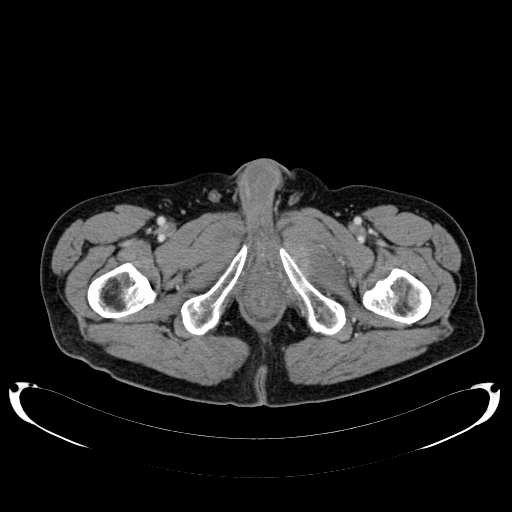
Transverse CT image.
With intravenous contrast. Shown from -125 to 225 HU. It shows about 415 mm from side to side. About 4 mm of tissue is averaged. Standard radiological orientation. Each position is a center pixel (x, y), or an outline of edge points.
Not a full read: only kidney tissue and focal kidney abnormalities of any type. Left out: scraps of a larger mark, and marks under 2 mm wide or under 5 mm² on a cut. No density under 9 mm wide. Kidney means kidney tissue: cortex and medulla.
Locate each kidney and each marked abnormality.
This slice is about 24 cm below the level of the kidneys and shows no kidney.